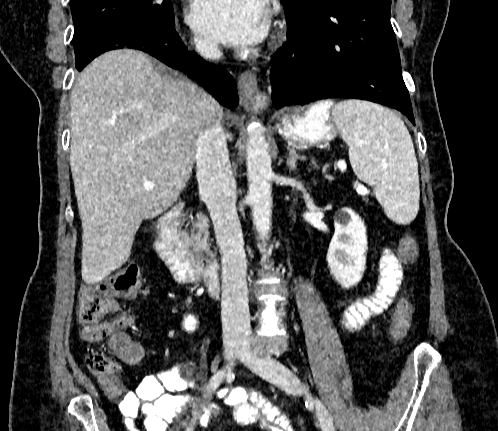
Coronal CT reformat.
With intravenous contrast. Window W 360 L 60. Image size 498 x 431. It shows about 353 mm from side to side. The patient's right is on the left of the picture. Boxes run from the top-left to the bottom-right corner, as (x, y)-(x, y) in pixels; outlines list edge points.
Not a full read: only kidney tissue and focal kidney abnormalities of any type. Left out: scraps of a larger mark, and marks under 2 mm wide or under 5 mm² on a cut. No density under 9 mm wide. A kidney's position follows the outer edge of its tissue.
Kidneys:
The right kidney is not seen on this cut. Left kidney tissue: outline (344, 208) (348, 208) (349, 210) (354, 212) (356, 217) (361, 220) (362, 231) (367, 235) (364, 272) (352, 286) (347, 286) (340, 281) (333, 272) (330, 272) (328, 265) (329, 248) (335, 234) (335, 222) (338, 221) (341, 224) (345, 224) (350, 218) (343, 211).
- Abnormality of the left kidney, 1.1 x 1.1 cm, at (333, 208)-(351, 225); mean about 10 HU, hypodense to the adjacent parenchyma (215 HU).